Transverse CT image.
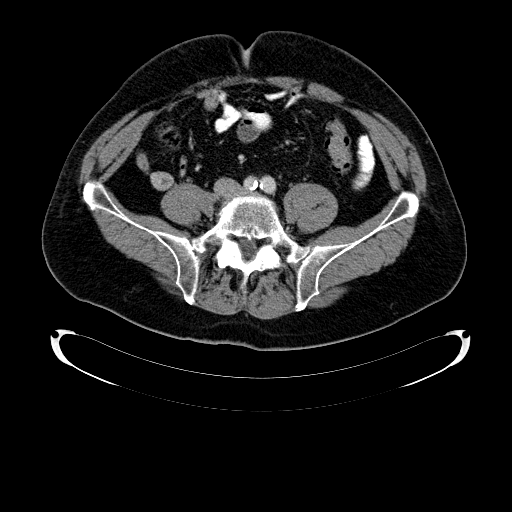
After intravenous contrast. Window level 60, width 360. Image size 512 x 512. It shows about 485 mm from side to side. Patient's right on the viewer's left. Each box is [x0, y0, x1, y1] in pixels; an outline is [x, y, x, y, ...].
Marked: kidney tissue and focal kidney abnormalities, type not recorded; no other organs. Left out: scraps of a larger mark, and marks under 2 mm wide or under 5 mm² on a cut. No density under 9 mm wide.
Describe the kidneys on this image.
This slice is about 4 cm below the level of the kidneys and shows no kidney.